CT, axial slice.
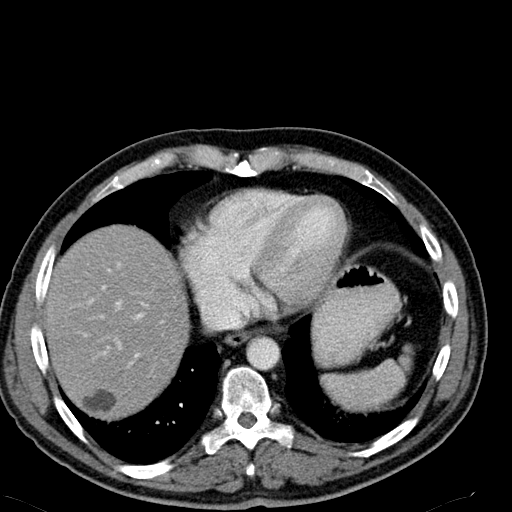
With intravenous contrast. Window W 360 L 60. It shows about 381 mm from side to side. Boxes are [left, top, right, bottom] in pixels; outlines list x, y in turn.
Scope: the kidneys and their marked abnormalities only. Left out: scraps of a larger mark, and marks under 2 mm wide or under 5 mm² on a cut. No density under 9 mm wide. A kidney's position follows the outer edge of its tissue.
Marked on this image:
No kidney is on this slice, which lies about 7 cm above the level of the kidneys.